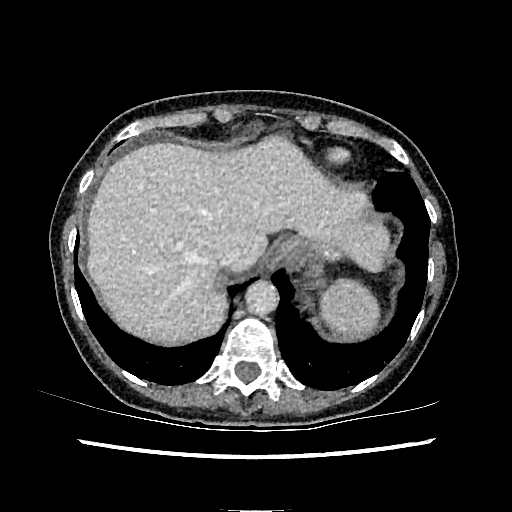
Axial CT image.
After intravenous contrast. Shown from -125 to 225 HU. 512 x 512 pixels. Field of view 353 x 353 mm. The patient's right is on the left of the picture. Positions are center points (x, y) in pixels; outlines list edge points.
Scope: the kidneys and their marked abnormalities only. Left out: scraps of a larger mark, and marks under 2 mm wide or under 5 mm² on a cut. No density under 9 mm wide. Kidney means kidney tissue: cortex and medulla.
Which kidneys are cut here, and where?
This slice is about 3 cm above the level of the kidneys and shows no kidney.
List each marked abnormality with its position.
None.